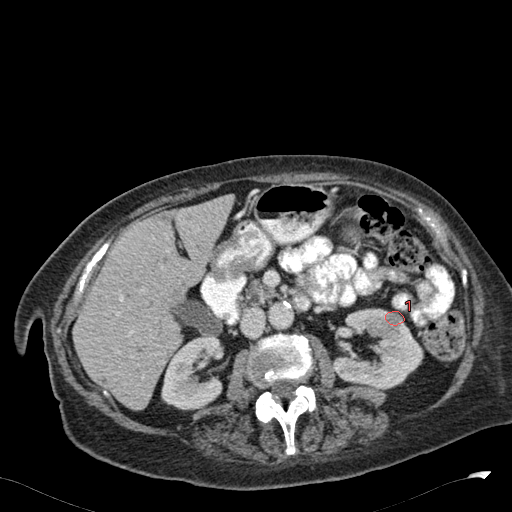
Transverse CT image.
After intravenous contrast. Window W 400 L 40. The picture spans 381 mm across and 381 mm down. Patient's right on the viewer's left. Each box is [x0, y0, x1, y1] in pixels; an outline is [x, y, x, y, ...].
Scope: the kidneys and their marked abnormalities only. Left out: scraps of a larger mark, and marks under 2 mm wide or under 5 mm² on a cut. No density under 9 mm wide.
Right kidney tissue: outline [202, 336, 212, 336, 217, 338, 221, 342, 221, 348, 215, 355, 202, 356, 197, 359, 194, 362, 193, 371, 191, 373, 195, 378, 195, 381, 200, 385, 210, 378, 217, 379, 222, 384, 221, 393, 213, 401, 204, 407, 195, 410, 182, 410, 166, 404, 162, 400, 162, 389, 168, 365, 181, 348, 195, 338]; the slice crosses its interpolar region. Left kidney tissue: outline [365, 309, 384, 309, 390, 312, 387, 316, 387, 319, 394, 324, 403, 321, 403, 323, 409, 329, 411, 335, 423, 351, 423, 361, 418, 368, 411, 372, 400, 385, 391, 389, 379, 389, 362, 383, 347, 382, 342, 380, 334, 369, 334, 361, 339, 357, 356, 359, 358, 361, 366, 361, 372, 366, 378, 367, 382, 365, 381, 355, 384, 348, 380, 345, 381, 338, 378, 336, 371, 336, 370, 333, 365, 329, 360, 330, 358, 328, 352, 328, 346, 323, 346, 318, 349, 314], at the level of its interpolar region.
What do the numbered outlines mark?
1. 12 x 9 mm lesion of the left kidney, anterior part.